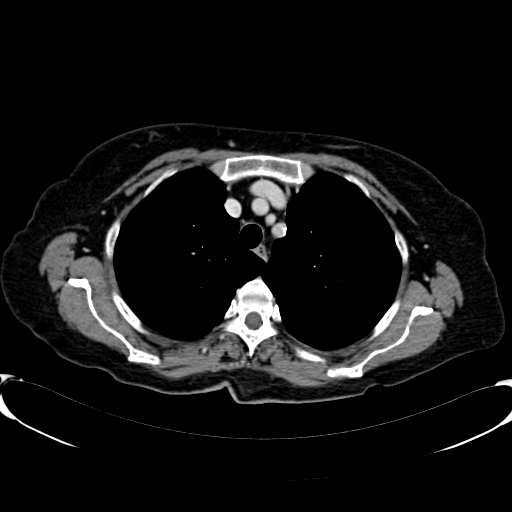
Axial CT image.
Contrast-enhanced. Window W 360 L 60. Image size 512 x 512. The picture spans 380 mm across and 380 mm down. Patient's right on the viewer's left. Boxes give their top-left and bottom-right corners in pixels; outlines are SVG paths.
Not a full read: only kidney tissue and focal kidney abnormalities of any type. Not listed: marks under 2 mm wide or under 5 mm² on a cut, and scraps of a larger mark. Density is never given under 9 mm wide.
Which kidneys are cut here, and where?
The slice lies above the level of the kidney, by about 24 cm; no kidney tissue is cut.
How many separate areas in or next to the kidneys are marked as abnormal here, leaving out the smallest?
None.